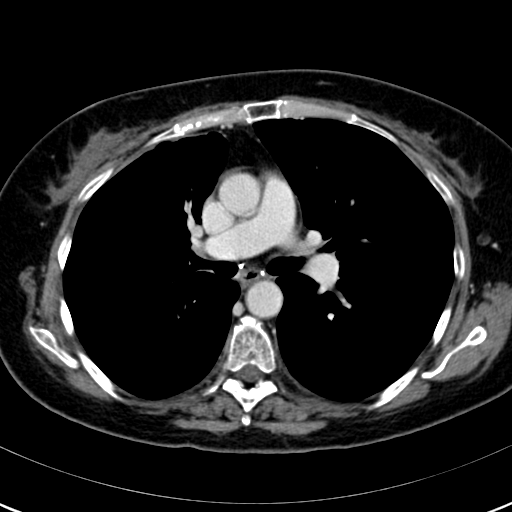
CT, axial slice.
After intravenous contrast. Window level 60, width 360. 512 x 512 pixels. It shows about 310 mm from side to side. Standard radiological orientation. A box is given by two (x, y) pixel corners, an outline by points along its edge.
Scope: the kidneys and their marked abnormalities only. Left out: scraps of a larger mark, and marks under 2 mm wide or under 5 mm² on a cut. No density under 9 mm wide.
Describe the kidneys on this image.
No kidney is on this slice, which lies roughly 13 cm above the level of the kidneys.